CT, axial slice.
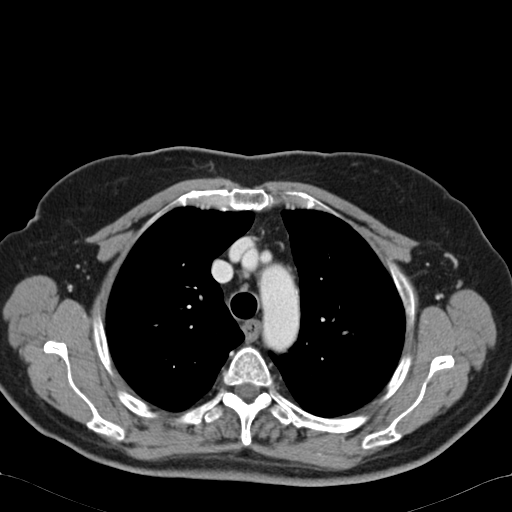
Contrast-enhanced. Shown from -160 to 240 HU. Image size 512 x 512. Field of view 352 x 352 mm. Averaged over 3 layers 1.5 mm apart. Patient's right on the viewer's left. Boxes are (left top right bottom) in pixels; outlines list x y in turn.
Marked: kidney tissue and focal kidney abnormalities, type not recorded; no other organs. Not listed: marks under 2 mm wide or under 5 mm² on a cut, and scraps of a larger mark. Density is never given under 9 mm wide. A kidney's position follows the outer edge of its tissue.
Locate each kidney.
The slice lies above the level of the kidney, by roughly 20 cm; no kidney tissue is cut.
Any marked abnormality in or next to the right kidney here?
No.
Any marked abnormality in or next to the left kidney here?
No.